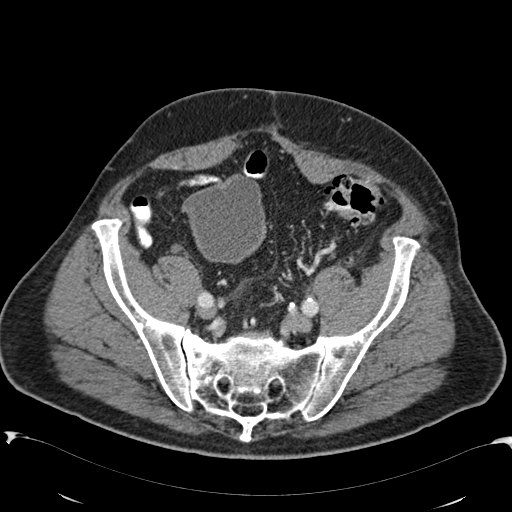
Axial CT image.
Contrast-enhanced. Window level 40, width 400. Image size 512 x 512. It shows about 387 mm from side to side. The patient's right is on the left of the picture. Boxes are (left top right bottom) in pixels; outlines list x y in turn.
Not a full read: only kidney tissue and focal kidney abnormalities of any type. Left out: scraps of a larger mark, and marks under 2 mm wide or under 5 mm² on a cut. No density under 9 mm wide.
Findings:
No kidney is on this slice, which lies roughly 10 cm below the level of the kidneys.